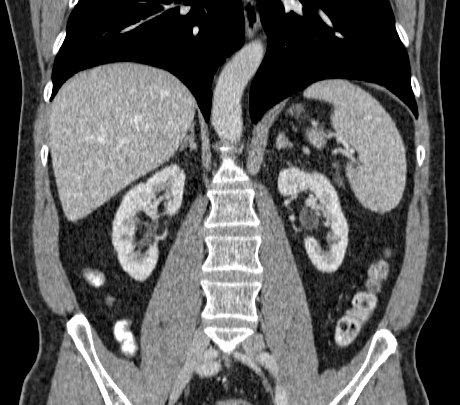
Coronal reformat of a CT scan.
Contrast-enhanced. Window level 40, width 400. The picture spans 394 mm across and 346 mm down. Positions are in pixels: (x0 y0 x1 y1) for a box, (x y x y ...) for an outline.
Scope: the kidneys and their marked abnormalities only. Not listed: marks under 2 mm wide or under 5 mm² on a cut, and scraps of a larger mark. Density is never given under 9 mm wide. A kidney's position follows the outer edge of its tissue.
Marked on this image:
Right kidney tissue: outline (169 167 179 167 184 169 185 191 182 197 181 207 176 214 169 214 167 204 168 203 162 196 157 196 153 199 151 203 146 205 141 211 136 220 134 248 139 254 142 254 152 244 155 244 157 247 157 258 154 268 150 274 145 279 135 279 131 277 123 268 120 259 114 249 113 219 116 210 128 191 136 184 139 184 141 182 145 183 160 170 164 170). Left kidney tissue: outline (281 170 302 170 308 174 323 174 334 188 340 200 343 215 346 219 346 223 348 226 348 244 346 251 341 259 339 267 332 274 326 274 316 268 314 262 305 247 305 239 311 238 320 245 324 252 330 248 328 247 333 239 330 233 330 220 323 209 322 204 315 194 312 192 309 186 308 186 306 189 295 195 284 195 280 191 277 184).
No focal lesion is recorded in either kidney on this cut.